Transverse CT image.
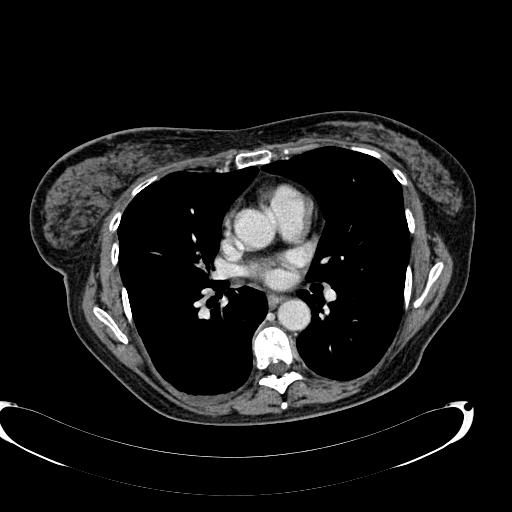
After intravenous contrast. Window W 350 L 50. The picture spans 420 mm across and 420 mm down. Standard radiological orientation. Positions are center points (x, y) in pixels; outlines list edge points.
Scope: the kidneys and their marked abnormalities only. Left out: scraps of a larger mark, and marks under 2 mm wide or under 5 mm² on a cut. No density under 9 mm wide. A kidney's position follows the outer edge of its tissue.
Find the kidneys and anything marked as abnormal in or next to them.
This slice is roughly 12 cm above the level of the kidneys and shows no kidney.